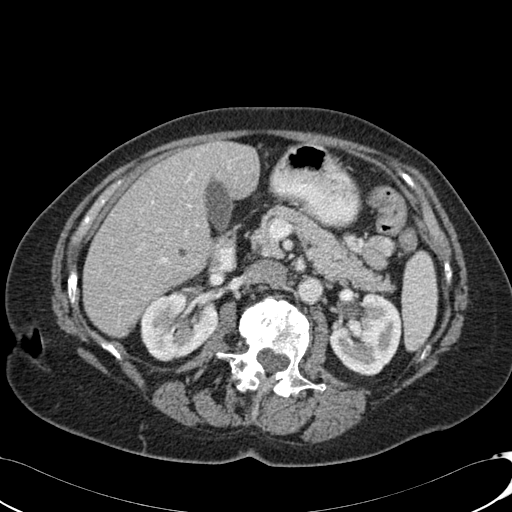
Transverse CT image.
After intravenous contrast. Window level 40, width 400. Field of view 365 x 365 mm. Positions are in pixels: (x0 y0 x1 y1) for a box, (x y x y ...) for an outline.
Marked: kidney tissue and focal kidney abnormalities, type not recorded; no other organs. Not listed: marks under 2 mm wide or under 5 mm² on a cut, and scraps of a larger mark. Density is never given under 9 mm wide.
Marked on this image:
Right kidney tissue: (140 291 221 363). Left kidney (328 293 403 377), cut through its interpolar region.
No focal abnormality is marked in either kidney on this image.